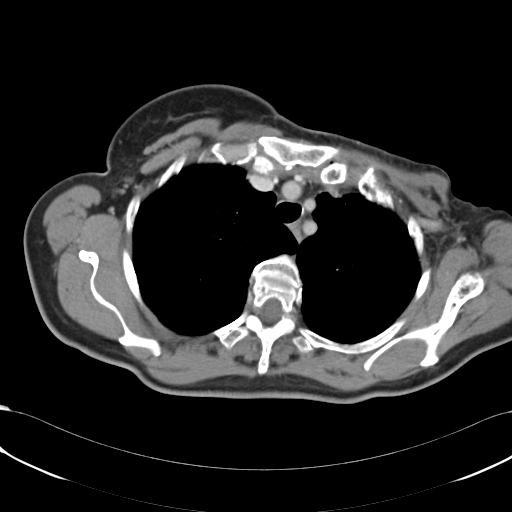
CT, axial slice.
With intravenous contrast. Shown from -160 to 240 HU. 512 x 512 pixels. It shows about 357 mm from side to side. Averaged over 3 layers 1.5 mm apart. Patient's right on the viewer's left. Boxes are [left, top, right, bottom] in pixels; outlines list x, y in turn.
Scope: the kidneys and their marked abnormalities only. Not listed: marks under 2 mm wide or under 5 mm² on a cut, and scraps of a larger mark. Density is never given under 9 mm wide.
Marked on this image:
This slice is roughly 24 cm above the level of the kidneys and shows no kidney.